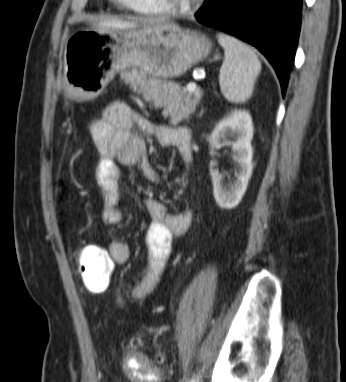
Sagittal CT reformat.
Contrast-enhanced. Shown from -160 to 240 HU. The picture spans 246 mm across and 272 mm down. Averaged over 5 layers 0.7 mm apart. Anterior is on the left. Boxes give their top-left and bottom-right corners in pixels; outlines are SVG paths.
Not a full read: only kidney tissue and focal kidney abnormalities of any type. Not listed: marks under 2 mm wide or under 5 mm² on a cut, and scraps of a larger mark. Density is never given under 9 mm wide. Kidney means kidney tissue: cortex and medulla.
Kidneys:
Left kidney tissue: outline M241 110L246 111L252 119L253 135L251 143L253 169L250 181L238 205L232 209H223L217 203L214 196L213 183L211 178V161L214 160L215 167L223 172L224 177L221 181L223 185L226 186L234 183L236 180L234 169L237 167V162L232 158V142L234 139L229 138L227 140L217 142L212 145L210 136L217 125L226 116L231 112H237Z.
No focal lesion is recorded in the left kidney on this cut.